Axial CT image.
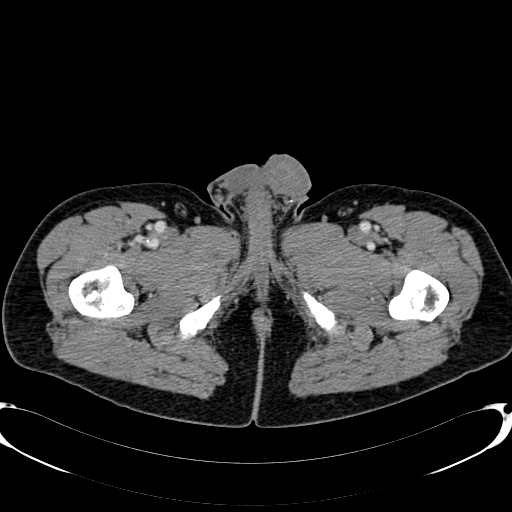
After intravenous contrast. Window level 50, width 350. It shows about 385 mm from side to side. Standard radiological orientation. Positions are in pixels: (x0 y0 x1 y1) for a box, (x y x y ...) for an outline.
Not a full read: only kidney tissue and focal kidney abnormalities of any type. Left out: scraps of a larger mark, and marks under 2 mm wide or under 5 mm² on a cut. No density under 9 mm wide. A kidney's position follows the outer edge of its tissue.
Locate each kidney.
No kidney is on this slice, which lies roughly 22 cm below the level of the kidneys.
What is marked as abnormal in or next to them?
None.